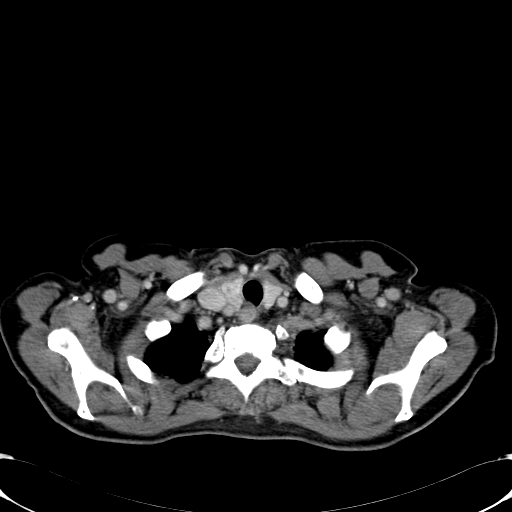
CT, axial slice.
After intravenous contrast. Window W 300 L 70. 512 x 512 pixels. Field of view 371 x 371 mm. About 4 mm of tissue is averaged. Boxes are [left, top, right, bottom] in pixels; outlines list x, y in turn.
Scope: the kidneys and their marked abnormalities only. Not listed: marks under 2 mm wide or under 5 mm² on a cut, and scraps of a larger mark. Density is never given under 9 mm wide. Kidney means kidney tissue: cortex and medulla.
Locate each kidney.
No kidney is on this slice, which lies roughly 28 cm above the level of the kidneys.
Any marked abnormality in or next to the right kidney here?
No.
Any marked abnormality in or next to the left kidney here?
No.